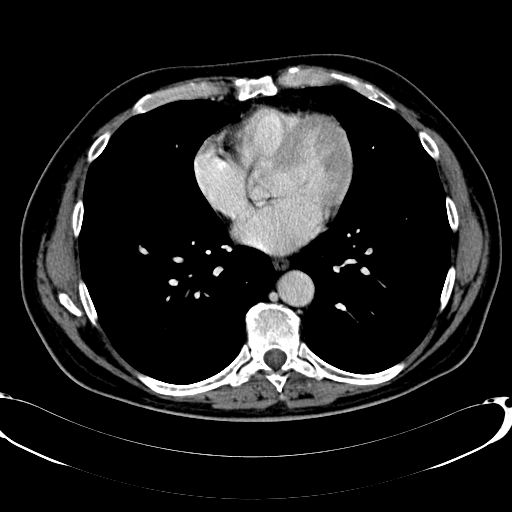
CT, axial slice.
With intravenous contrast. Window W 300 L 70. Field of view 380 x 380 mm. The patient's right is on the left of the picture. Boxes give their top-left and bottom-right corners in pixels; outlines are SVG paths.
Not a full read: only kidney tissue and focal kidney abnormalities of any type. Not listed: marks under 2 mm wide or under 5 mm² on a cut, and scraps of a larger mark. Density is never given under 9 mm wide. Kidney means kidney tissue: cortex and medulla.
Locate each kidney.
This slice is about 8 cm above the level of the kidneys and shows no kidney.
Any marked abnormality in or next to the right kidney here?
No.
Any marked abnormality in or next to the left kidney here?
No.